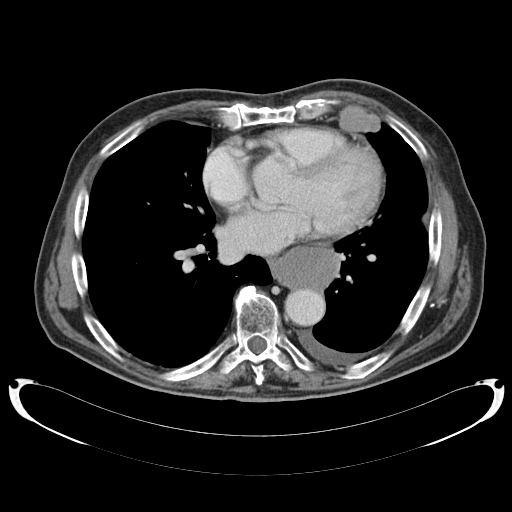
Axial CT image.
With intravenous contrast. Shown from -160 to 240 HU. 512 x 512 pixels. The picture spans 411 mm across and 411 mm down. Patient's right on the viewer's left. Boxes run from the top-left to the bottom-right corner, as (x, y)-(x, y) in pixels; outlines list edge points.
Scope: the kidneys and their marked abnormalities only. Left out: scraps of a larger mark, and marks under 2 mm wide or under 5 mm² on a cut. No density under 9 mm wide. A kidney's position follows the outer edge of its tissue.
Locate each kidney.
No kidney is on this slice, which lies about 11 cm above the level of the kidneys.
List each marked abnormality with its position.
None.